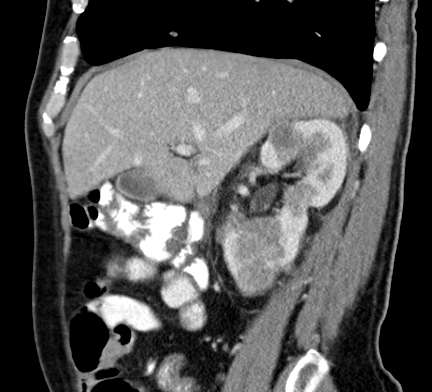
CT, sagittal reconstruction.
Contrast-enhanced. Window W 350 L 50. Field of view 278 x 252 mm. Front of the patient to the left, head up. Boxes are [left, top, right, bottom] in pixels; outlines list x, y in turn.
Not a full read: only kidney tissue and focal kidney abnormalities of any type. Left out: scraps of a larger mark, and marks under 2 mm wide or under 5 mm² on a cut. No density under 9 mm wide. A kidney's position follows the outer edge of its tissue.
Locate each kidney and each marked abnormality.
Right kidney tissue: in three parts, outline [242, 225, 246, 225, 248, 227, 248, 230, 245, 233, 242, 233, 240, 235, 243, 238, 249, 239, 249, 242, 245, 247, 234, 250, 242, 254, 241, 259, 243, 263, 243, 266, 234, 275, 227, 265, 224, 257, 223, 236, 224, 230, 226, 227, 235, 228], outline [314, 119, 325, 119, 339, 127, 348, 144, 347, 163, 344, 181, 327, 203, 321, 207, 306, 208, 299, 202, 299, 190, 302, 187, 310, 185, 308, 184, 300, 183, 304, 179, 307, 172, 305, 167, 298, 162, 293, 162, 285, 167, 268, 167, 261, 164, 261, 149, 265, 145, 268, 137, 271, 137, 271, 142, 277, 148, 286, 148, 288, 146, 288, 138, 292, 128, 290, 122, 309, 121] and outline [284, 207, 293, 210, 306, 209, 309, 220, 299, 238, 299, 246, 296, 260, 294, 263, 289, 263, 283, 267, 279, 261, 284, 255, 286, 247, 280, 244, 280, 223, 275, 217, 280, 213].
[{"finding": "focal lesion", "kidney": "right", "size": "51 x 33 mm", "density": "about 80 HU inside, hypodense to the adjacent parenchyma (145 HU)", "location": "outline [264, 217, 272, 217, 280, 221, 281, 244, 286, 246, 284, 257, 280, 262, 282, 264, 282, 270, 275, 276, 274, 280, 269, 286, 262, 289, 258, 293, 247, 293, 240, 287, 235, 279, 235, 275, 243, 264, 241, 262, 242, 255, 234, 249, 242, 248, 248, 242, 248, 239, 240, 237, 241, 233, 244, 233, 248, 229, 248, 224, 261, 220]"},
{"finding": "focal lesion", "kidney": "right", "site": "anterior upper pole", "size": "18 x 15 mm", "density": "average density 45 HU, hypodense to the adjacent parenchyma (95 HU)", "location": "[268, 122, 293, 150]"},
{"finding": "focal lesion", "kidney": "right", "site": "mid portion", "size": "20 x 18 mm", "density": "about 80 HU inside, darker than the nearby kidney tissue (about 125 HU)", "location": "[282, 183, 311, 211]"}]